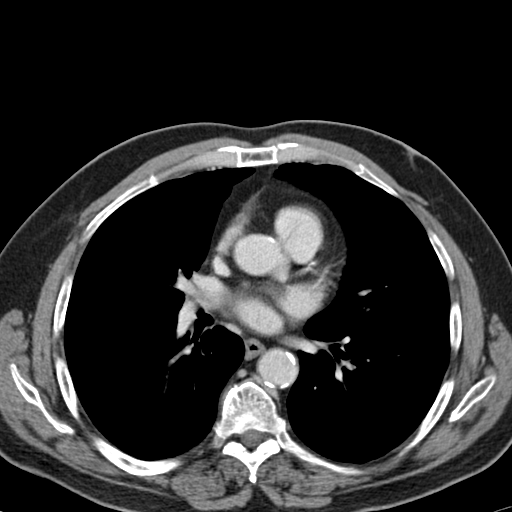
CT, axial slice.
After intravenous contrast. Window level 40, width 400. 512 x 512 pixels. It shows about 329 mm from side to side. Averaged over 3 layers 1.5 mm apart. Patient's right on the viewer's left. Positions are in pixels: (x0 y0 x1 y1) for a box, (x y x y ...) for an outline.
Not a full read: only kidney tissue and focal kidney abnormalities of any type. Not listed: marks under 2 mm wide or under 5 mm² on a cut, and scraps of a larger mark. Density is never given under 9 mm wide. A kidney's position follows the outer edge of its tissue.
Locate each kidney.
This slice is about 11 cm above the level of the kidneys and shows no kidney.
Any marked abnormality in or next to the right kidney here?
No.
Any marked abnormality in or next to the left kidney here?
No.